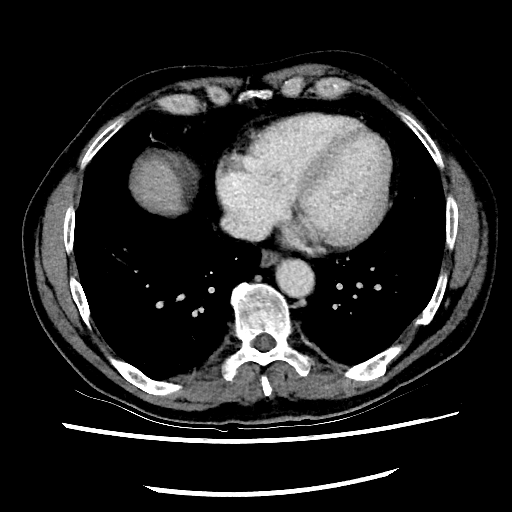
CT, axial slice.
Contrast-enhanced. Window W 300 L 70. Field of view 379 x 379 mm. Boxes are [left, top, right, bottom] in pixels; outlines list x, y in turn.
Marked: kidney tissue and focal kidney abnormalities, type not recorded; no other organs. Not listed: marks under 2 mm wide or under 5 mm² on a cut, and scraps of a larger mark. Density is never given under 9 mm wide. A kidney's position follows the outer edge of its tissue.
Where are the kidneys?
No kidney is on this slice, which lies roughly 9 cm above the level of the kidneys.
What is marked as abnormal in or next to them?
None.